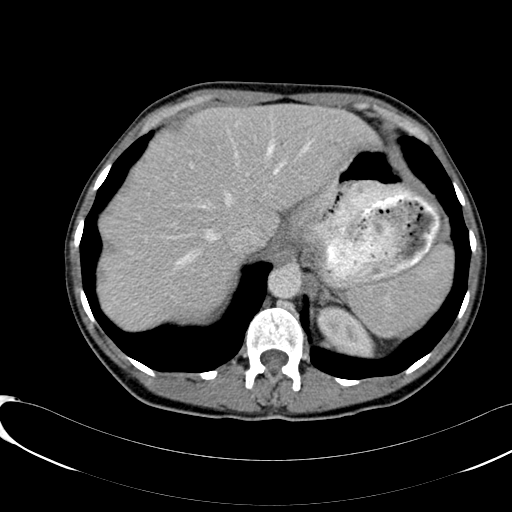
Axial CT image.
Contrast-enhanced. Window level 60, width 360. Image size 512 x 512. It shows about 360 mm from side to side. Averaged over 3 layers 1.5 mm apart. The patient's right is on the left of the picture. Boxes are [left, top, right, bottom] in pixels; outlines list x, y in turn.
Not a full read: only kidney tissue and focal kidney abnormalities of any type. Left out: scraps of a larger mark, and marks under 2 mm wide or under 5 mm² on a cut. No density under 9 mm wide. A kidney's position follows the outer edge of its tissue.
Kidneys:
The right kidney is not seen on this cut. The left renal parenchyma is at [316, 306, 375, 358], at the level of its upper pole.
The left kidney shows no marked abnormality here.